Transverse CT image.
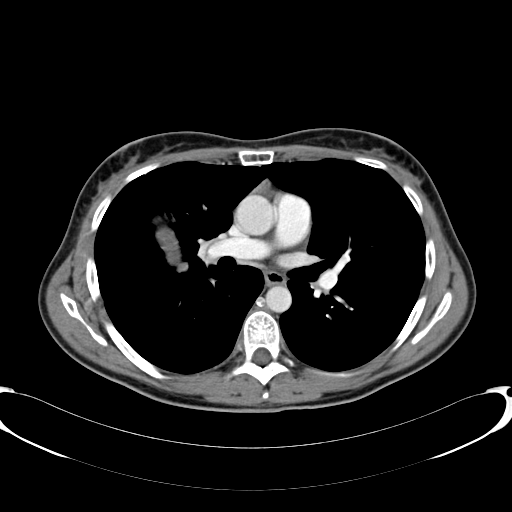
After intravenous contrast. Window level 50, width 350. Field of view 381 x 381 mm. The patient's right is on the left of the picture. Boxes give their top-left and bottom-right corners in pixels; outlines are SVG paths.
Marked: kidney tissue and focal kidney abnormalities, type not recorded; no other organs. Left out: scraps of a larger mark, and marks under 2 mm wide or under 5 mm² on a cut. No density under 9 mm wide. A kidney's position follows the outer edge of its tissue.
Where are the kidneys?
This slice is roughly 13 cm above the level of the kidneys and shows no kidney.
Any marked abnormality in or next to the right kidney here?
No.
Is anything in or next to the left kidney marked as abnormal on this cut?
No.